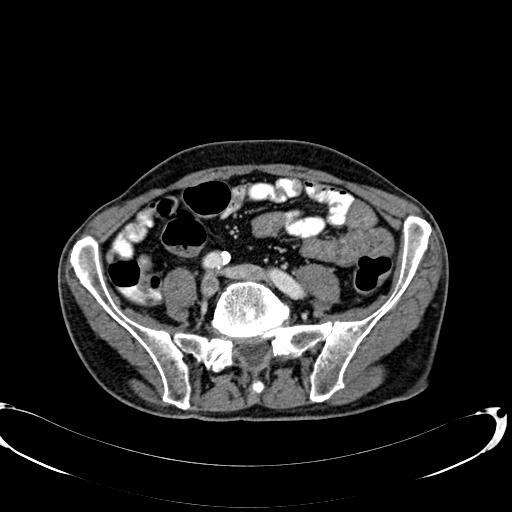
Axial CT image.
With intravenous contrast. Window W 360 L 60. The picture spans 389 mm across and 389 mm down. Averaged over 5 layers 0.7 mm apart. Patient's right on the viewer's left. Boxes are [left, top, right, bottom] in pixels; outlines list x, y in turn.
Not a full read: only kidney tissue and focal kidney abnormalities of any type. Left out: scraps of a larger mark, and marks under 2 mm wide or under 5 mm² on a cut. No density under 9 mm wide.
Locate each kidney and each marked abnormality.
This slice is about 6 cm below the level of the kidney and shows no kidney.